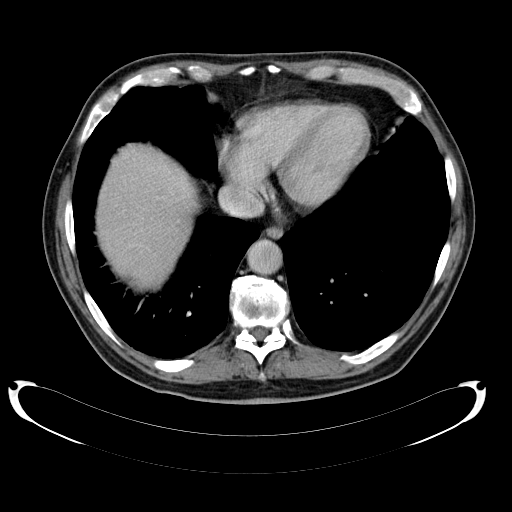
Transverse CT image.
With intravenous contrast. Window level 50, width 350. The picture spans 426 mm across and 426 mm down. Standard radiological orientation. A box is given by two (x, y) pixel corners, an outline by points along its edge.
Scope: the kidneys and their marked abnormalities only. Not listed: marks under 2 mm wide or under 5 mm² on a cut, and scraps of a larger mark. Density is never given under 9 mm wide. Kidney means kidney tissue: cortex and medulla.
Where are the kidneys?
This slice is about 5 cm above the level of the kidneys and shows no kidney.
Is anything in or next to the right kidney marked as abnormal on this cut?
No.
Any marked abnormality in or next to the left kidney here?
No.